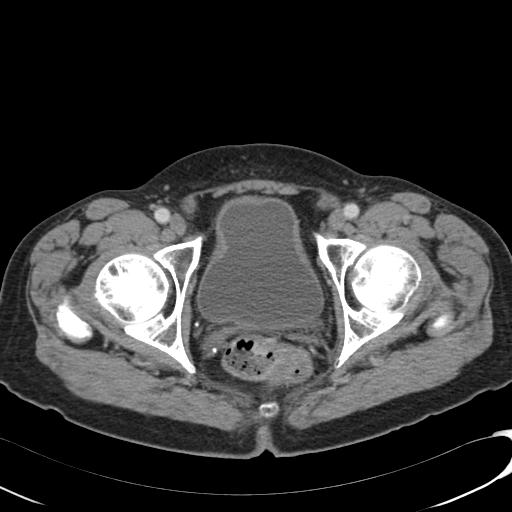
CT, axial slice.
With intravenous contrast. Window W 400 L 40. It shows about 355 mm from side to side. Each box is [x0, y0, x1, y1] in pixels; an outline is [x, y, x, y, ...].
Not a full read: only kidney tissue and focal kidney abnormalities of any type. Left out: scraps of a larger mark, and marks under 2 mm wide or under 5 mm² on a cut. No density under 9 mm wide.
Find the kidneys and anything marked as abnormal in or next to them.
No kidney is on this slice, which lies roughly 16 cm below the level of the kidneys.